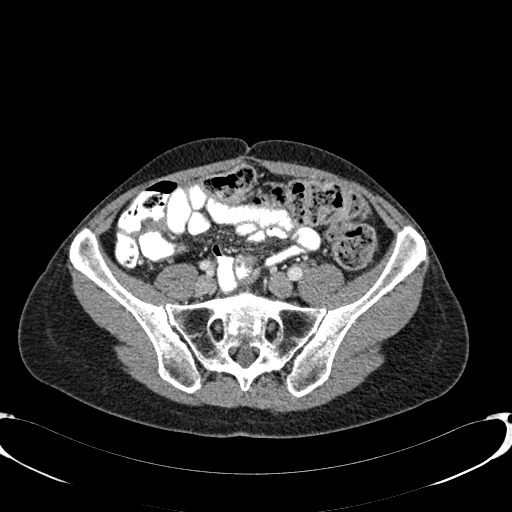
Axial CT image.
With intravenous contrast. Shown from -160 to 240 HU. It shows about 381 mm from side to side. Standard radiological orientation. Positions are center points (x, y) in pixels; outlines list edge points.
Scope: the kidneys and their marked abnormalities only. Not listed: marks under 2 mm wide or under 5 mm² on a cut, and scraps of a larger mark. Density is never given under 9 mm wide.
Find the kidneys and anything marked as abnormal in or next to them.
No kidney is on this slice, which lies roughly 8 cm below the level of the kidneys.